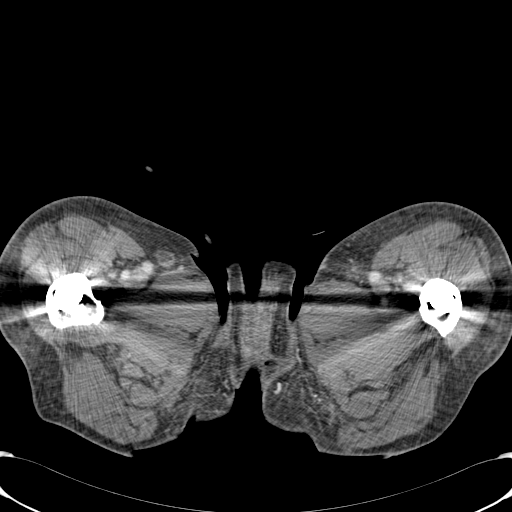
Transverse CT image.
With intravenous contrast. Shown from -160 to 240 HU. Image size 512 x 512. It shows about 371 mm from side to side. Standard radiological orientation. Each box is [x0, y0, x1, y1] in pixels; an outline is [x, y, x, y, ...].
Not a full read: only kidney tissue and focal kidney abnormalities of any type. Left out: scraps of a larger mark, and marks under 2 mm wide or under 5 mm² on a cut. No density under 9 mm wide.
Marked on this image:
The slice lies below the level of the kidneys, by roughly 24 cm; no kidney tissue is cut.